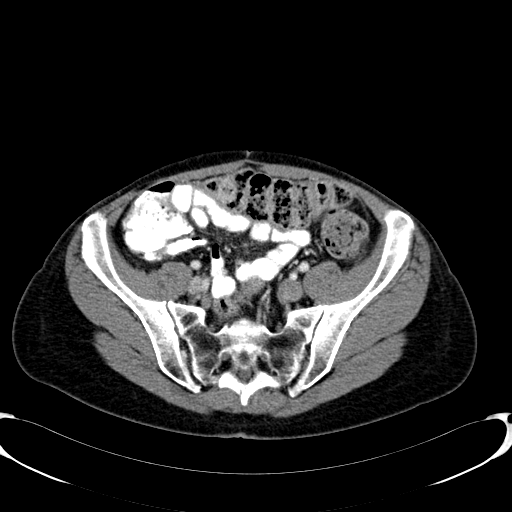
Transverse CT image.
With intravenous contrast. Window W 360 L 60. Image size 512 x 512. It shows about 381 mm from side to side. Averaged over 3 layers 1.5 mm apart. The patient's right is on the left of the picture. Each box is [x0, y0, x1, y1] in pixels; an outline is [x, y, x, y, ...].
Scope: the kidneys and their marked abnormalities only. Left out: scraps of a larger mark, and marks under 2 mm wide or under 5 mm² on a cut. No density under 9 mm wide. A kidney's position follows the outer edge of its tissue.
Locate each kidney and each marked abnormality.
This slice is about 9 cm below the level of the kidneys and shows no kidney.